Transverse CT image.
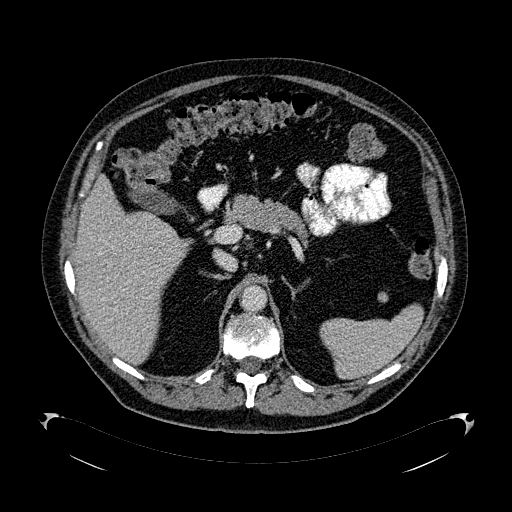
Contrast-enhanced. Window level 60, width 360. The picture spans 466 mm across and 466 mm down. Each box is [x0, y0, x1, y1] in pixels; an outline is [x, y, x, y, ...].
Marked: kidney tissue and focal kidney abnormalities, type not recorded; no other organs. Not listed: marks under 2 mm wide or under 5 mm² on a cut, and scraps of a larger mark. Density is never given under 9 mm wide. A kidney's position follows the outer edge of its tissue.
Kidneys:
No kidney is on this slice, which lies less than 3 cm above the level of the kidneys.